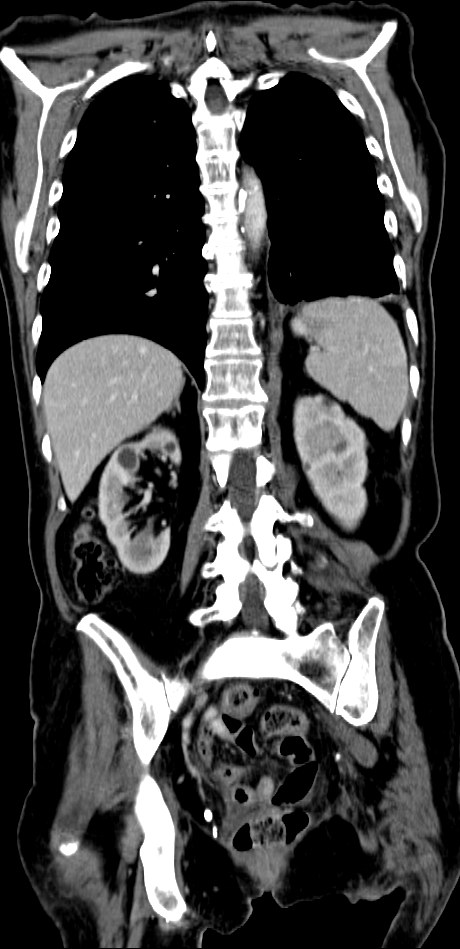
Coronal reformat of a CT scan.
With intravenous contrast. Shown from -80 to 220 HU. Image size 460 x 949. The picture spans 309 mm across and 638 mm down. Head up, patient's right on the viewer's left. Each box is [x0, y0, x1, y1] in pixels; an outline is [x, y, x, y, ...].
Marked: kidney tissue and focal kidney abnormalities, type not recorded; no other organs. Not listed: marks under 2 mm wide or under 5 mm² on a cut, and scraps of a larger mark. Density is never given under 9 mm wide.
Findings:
Right kidney tissue: outline [158, 430, 169, 431, 177, 441, 180, 453, 180, 460, 178, 463, 174, 463, 168, 455, 149, 450, 143, 453, 137, 459, 135, 453, 129, 448, 124, 449, 119, 454, 118, 458, 119, 461, 126, 469, 136, 468, 134, 476, 124, 489, 125, 509, 127, 518, 132, 529, 131, 537, 133, 538, 138, 534, 154, 534, 156, 536, 167, 528, 170, 531, 170, 544, 163, 562, 152, 573, 140, 575, 131, 571, 121, 561, 117, 551, 108, 536, 106, 529, 100, 518, 99, 491, 102, 475, 106, 469, 106, 465, 110, 461, 117, 448, 127, 442, 142, 439, 153, 431]. Left kidney tissue: outline [316, 395, 324, 396, 324, 403, 328, 407, 333, 403, 338, 404, 345, 415, 355, 422, 356, 425, 363, 431, 366, 439, 367, 474, 364, 488, 367, 497, 367, 503, 364, 514, 358, 522, 357, 526, 353, 529, 348, 529, 338, 522, 328, 512, 315, 494, 307, 476, 307, 471, 310, 467, 309, 465, 307, 463, 304, 465, 301, 463, 298, 450, 295, 444, 294, 410, 296, 402, 301, 398, 307, 396, 312, 397].
The right kidney has a lesion of 15 x 12 mm, lateral part, at [117, 446, 137, 470]; mean about 5 HU, near water density, lower than the kidney tissue beside it (about 120 HU).
Right renal lesion, at [134, 546, 142, 551]; seen only at its margin on this cut.
8 x 6 mm lesion of the right kidney, medial upper pole, at [165, 441, 176, 454].
Lesion of the left kidney, medial interpolar region, 6 x 5 mm, at [302, 461, 311, 473].
Left renal lesion, at [322, 393, 335, 408]; only its edge is cut here.
The left kidney has a lesion of 10 x 5 mm, interpolar region, at [336, 439, 348, 454].